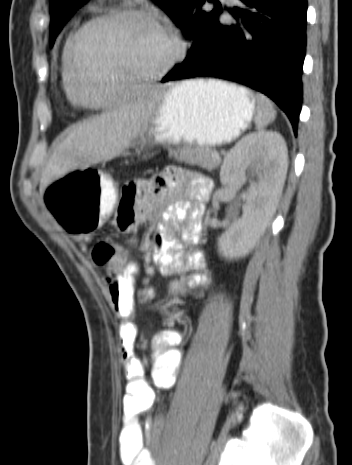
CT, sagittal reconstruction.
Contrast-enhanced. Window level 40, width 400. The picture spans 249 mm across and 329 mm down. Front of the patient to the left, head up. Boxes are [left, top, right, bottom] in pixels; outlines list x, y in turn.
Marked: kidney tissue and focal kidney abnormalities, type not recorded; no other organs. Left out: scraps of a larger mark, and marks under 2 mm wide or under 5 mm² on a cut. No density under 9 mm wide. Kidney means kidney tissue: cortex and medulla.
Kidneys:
Left kidney tissue: outline [261, 132, 279, 132, 283, 136, 287, 148, 287, 174, 280, 198, 280, 204, 274, 214, 270, 225, 249, 254, 245, 257, 238, 259, 227, 259, 219, 252, 219, 242, 221, 236, 242, 212, 247, 193, 258, 180, 258, 176, 256, 173, 256, 168, 254, 166, 247, 171, 247, 179, 245, 184, 221, 182, 221, 168, 223, 161, 242, 138, 249, 134].
No abnormality is recorded in the left kidney on this cut.